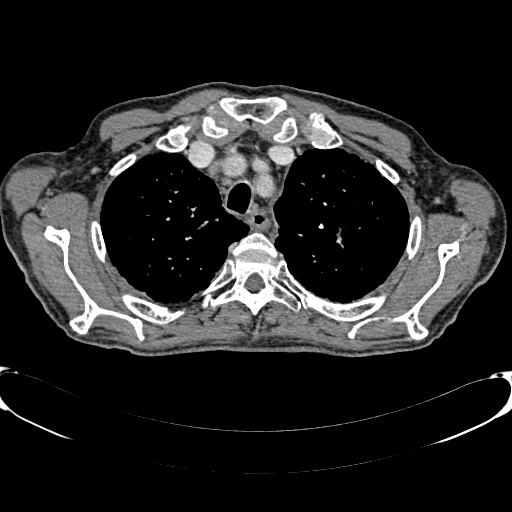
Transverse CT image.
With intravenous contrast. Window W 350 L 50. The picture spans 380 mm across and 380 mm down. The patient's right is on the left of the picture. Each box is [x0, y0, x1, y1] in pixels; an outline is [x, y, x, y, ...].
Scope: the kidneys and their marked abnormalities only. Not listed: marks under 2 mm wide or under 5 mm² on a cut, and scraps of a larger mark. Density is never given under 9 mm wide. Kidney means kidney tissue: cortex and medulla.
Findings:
The slice lies above the level of the kidneys, by roughly 22 cm; no kidney tissue is cut.